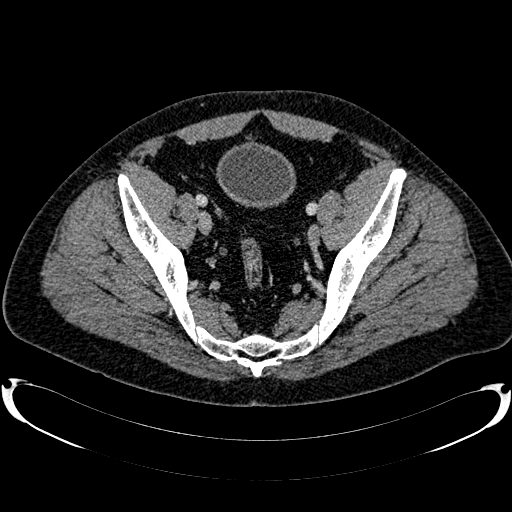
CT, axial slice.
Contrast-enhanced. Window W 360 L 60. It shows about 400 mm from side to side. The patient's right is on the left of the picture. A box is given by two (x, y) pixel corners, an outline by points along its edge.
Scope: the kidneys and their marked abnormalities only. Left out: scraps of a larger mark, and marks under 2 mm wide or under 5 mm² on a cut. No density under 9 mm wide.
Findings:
The slice lies below the level of the kidneys, by roughly 14 cm; no kidney tissue is cut.